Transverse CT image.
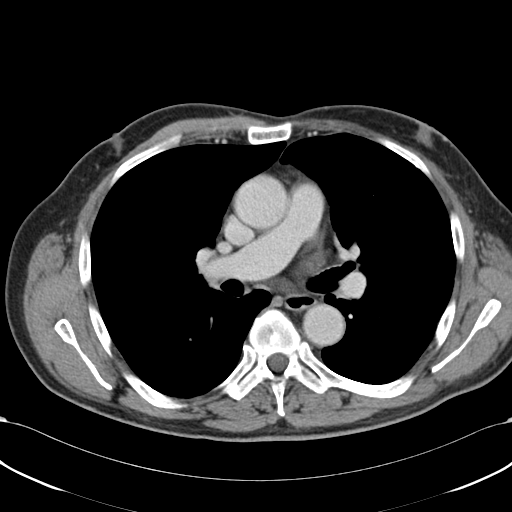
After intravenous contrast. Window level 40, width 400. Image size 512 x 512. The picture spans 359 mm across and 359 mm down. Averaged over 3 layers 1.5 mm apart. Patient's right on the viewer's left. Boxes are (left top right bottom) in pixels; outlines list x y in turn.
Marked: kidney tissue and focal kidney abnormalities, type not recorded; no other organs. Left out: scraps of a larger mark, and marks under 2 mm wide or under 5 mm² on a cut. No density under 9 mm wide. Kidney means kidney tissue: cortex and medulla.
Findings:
This slice is roughly 17 cm above the level of the kidneys and shows no kidney.